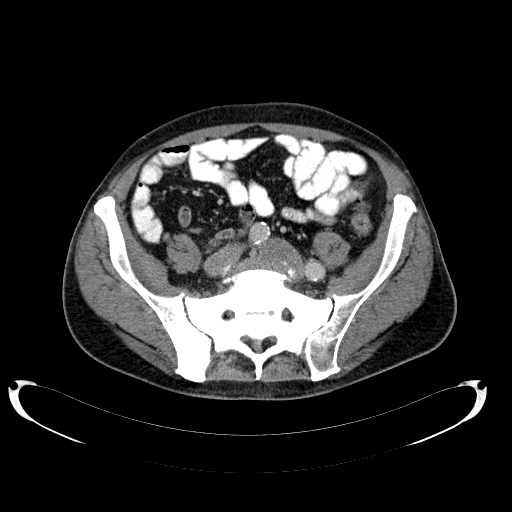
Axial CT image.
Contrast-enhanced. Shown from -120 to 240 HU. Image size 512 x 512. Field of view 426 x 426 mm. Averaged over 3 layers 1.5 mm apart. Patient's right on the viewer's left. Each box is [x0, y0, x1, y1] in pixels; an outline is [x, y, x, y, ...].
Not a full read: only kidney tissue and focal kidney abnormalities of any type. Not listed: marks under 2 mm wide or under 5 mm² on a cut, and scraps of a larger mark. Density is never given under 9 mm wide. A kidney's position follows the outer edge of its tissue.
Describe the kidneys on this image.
No kidney is on this slice, which lies roughly 6 cm below the level of the kidneys.